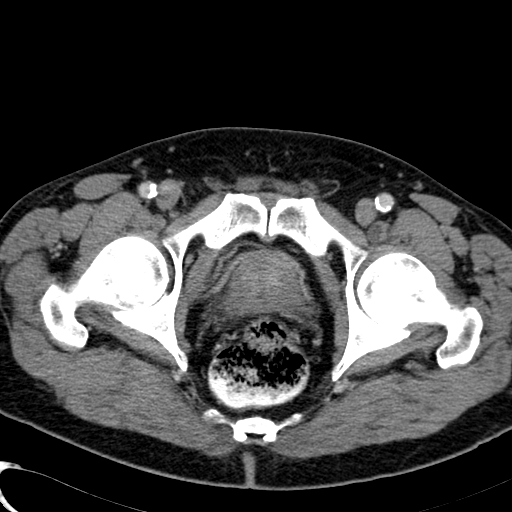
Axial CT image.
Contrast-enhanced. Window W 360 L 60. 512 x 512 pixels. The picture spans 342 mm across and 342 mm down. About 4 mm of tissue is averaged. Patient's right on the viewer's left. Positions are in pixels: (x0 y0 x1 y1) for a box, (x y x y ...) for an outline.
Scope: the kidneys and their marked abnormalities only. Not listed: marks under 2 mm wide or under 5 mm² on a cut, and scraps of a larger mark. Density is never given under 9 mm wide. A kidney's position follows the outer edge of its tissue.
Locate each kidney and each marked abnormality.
No kidney is on this slice, which lies about 15 cm below the level of the kidneys.